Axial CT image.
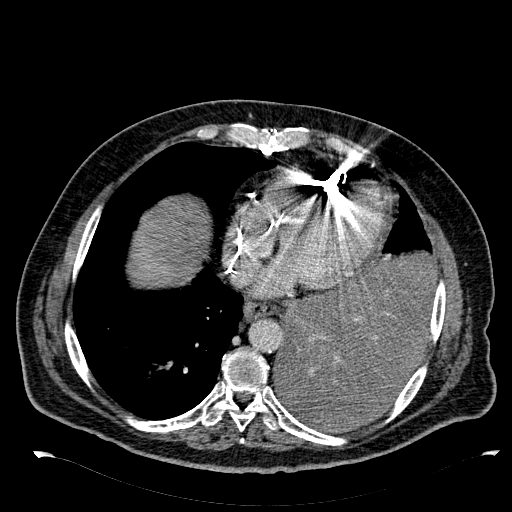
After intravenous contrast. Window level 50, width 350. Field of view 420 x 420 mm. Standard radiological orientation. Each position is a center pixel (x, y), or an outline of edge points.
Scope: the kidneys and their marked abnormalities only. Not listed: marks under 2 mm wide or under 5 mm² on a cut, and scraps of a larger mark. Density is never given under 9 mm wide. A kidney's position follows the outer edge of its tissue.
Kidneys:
The slice lies above the level of the kidneys, by about 11 cm; no kidney tissue is cut.